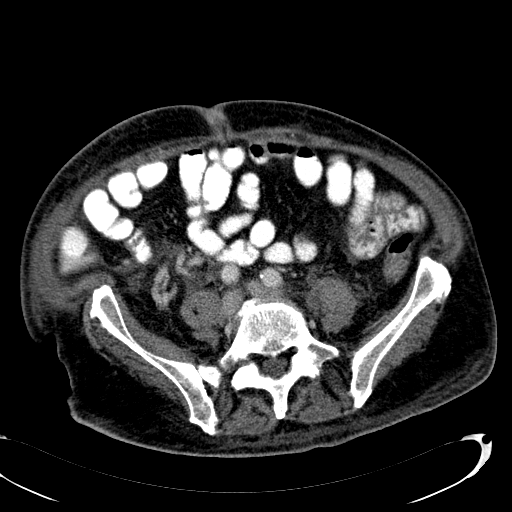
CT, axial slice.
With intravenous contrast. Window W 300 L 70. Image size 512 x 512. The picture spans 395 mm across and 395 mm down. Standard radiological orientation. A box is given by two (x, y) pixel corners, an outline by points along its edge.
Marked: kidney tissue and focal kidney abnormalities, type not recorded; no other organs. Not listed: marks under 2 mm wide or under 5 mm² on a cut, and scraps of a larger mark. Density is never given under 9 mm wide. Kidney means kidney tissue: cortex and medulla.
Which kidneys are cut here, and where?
No kidney is on this slice, which lies less than 3 cm below the level of the kidneys.
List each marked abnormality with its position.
None.